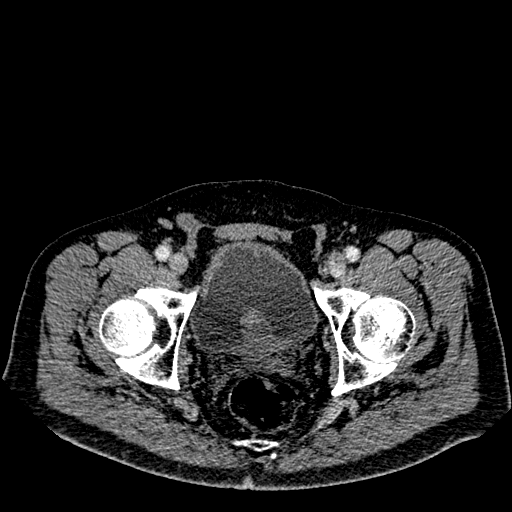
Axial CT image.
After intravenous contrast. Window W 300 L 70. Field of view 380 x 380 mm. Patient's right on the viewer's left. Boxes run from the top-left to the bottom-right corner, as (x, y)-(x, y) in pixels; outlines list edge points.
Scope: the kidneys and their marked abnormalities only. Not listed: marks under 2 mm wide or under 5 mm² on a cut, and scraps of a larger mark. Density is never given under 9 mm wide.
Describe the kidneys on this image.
This slice is about 15 cm below the level of the kidney and shows no kidney.